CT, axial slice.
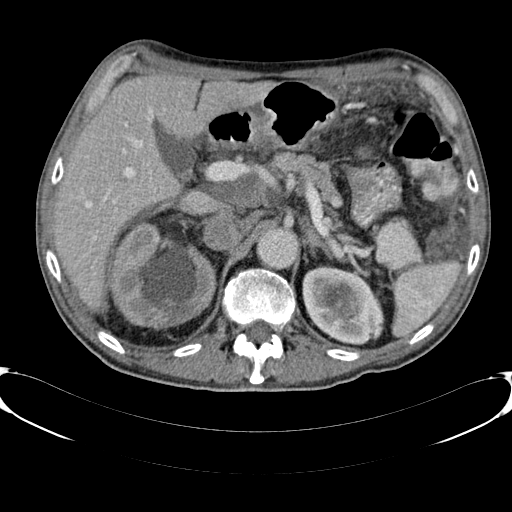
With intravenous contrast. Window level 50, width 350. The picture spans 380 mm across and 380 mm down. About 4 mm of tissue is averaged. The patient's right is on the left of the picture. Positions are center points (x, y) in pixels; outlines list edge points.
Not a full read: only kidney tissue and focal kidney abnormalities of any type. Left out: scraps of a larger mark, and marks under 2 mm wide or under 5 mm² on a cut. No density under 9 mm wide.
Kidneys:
Right kidney tissue: outline (142, 223) (153, 224) (158, 230) (160, 237) (158, 247) (151, 259) (148, 261) (142, 274) (145, 281) (143, 298) (146, 301) (154, 304) (179, 304) (186, 301) (196, 293) (198, 284) (191, 258) (191, 254) (194, 251) (210, 263) (214, 269) (215, 293) (211, 302) (199, 314) (179, 323) (182, 325) (164, 329) (153, 329) (152, 327) (136, 325) (127, 319) (124, 312) (117, 305) (113, 291) (109, 287) (108, 268) (110, 260) (114, 257) (115, 250) (126, 234) (136, 225). Left kidney tissue: outline (317, 266) (335, 266) (337, 268) (341, 268) (342, 270) (355, 272) (365, 279) (376, 296) (378, 307) (378, 308) (380, 306) (381, 313) (383, 316) (383, 323) (379, 325) (380, 327) (383, 327) (382, 332) (378, 335) (377, 339) (371, 333) (370, 333) (368, 335) (369, 338) (365, 342) (360, 344) (351, 344) (337, 341) (323, 333) (311, 320) (304, 301) (303, 285) (305, 278) (312, 272) (310, 270) (318, 269) (319, 268), cut through its upper third.
2.1 x 1.3 cm focal abnormality of the left kidney, anterior part, at center (337, 294); average density 15 HU, close to water in density, darker than the nearby kidney tissue (about 75 HU). Focal abnormality of the left kidney, posterolateral part, 0.5 x 0.4 cm, at center (371, 336).
No focal abnormality is recorded in the right kidney on this cut.